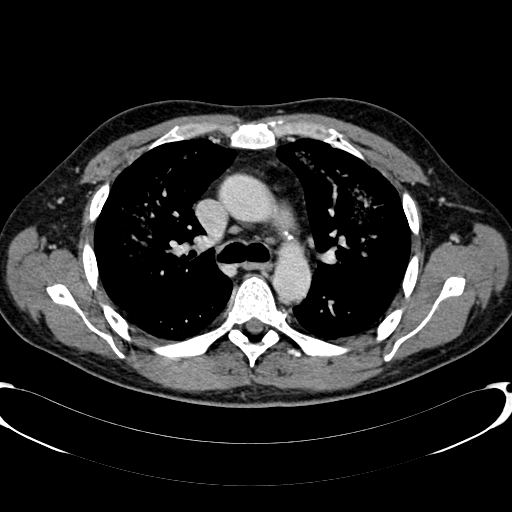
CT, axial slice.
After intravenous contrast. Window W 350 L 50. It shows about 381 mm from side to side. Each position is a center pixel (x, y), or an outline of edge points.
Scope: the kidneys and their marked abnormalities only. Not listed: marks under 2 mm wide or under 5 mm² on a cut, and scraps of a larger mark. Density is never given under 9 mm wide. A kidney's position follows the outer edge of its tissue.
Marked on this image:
No kidney is on this slice, which lies roughly 15 cm above the level of the kidneys.